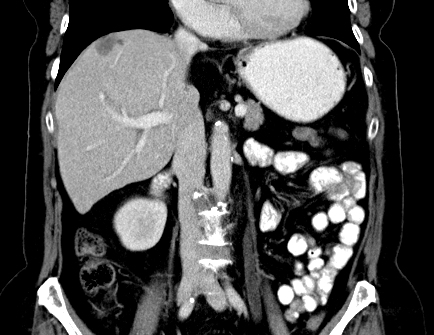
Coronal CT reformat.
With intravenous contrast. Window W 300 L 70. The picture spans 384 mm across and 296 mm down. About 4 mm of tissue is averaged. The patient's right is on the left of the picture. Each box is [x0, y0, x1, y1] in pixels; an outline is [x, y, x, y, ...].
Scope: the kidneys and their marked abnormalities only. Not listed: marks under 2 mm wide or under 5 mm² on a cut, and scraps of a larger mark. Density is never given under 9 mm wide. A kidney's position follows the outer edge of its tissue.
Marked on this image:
The right renal parenchyma is at [113, 196, 169, 253]. The left kidney is not seen on this cut.
The right kidney shows no marked abnormality here.